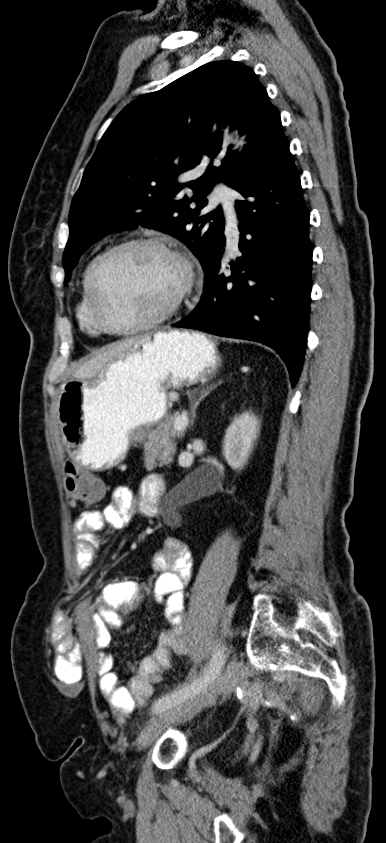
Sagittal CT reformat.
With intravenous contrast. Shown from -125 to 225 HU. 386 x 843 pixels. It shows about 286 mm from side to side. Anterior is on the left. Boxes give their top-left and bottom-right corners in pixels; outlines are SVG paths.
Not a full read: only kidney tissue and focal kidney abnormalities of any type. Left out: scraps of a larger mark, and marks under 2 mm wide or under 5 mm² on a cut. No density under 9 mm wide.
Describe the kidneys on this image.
The left renal parenchyma is at x1=223 y1=413 x2=261 y2=471.
No focal abnormality is marked in the left kidney on this image.